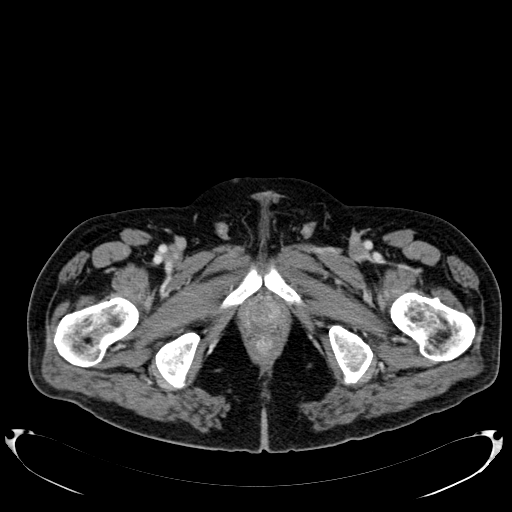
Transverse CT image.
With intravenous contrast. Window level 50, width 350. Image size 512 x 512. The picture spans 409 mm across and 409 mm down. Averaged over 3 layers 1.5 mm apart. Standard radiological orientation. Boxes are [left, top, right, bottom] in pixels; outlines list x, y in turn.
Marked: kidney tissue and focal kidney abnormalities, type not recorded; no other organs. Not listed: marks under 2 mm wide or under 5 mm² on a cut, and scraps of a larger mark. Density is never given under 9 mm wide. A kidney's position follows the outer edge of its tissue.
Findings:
This slice is about 23 cm below the level of the kidneys and shows no kidney.